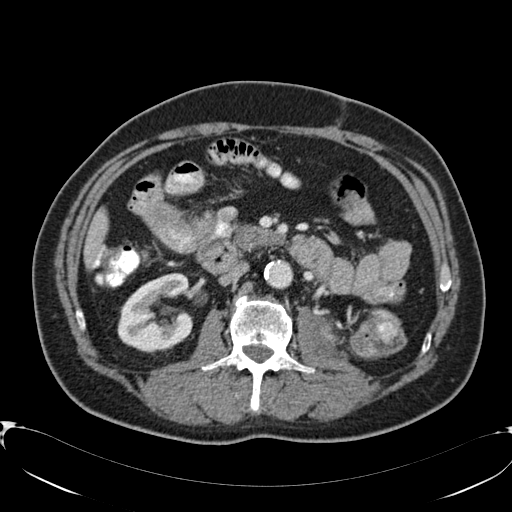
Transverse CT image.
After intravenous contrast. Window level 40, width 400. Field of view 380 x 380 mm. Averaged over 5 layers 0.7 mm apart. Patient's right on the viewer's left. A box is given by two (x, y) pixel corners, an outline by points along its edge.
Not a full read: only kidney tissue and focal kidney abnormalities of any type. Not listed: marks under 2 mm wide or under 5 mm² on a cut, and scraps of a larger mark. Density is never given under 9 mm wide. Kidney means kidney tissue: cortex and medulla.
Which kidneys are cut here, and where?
Right kidney tissue: (116, 271)-(194, 352), cut through its mid portion. The left kidney is absent.
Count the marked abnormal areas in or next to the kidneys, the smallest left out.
None.
The right kidney shows no marked lesion here.